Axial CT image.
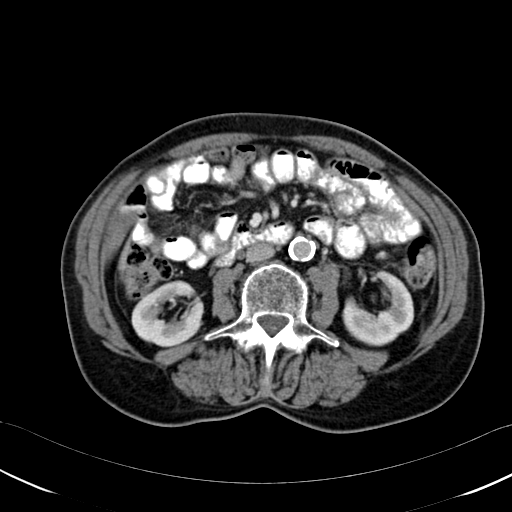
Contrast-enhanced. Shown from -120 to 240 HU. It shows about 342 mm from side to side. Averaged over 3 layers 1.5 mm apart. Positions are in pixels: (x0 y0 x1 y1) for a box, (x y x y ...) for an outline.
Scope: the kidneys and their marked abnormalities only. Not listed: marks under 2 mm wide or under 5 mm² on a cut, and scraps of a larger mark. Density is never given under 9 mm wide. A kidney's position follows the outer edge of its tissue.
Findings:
The right renal parenchyma is at (129 279 206 348). The left renal parenchyma is at (341 269 416 348).
No lesion is recorded in either kidney on this cut.